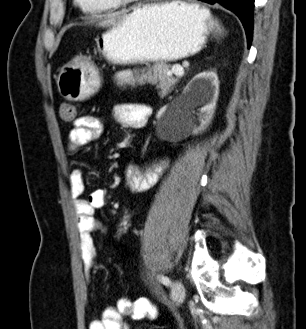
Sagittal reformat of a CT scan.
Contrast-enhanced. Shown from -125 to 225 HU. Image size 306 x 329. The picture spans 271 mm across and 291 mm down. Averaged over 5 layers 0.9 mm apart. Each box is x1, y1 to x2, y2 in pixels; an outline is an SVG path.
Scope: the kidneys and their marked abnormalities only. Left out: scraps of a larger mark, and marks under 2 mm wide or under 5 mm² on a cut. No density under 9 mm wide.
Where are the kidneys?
Left kidney tissue: outline M205 71H213L216 73V76L219 80L218 100L208 126L202 133L195 134L198 122L201 118L200 113L203 108L212 99L213 87L211 85V81L207 78H201L197 80H193L198 74Z.
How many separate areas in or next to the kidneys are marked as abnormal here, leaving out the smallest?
None.
No focal abnormality is marked in the left kidney on this image.